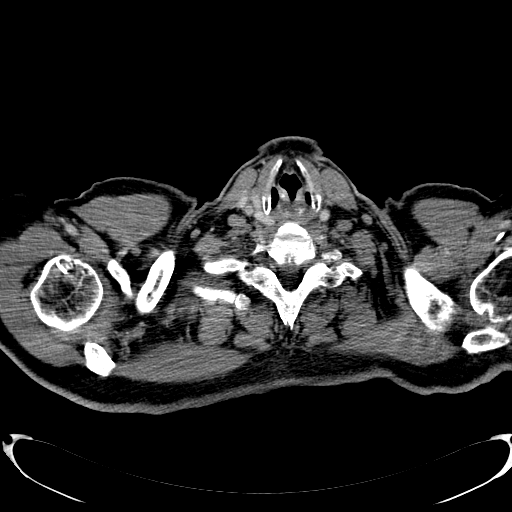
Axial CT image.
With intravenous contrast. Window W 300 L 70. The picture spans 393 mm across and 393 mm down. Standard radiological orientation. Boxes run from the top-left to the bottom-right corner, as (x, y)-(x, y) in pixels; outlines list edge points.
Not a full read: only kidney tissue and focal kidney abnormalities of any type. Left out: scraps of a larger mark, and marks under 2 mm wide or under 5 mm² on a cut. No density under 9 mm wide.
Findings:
This slice is roughly 30 cm above the level of the kidneys and shows no kidney.